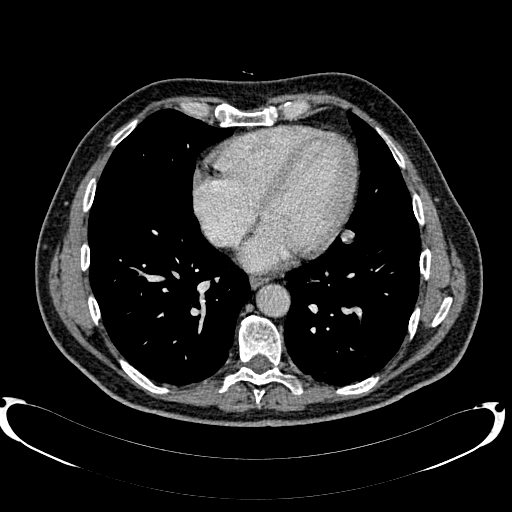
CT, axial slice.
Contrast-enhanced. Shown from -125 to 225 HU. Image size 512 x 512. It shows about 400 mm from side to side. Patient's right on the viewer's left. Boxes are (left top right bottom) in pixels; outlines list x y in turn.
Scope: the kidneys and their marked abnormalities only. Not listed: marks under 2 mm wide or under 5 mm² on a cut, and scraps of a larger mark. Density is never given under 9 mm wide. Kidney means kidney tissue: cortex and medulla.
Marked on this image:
This slice is about 7 cm above the level of the kidneys and shows no kidney.